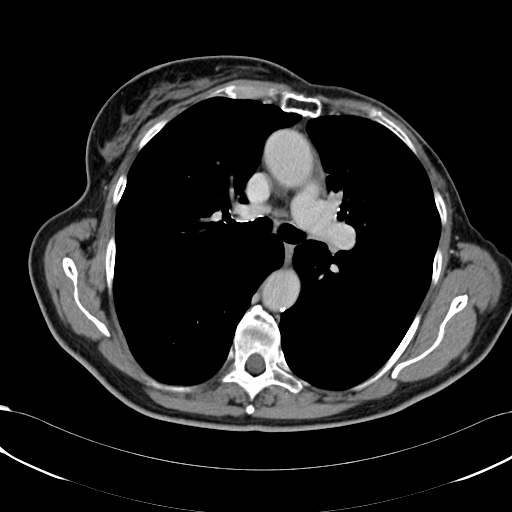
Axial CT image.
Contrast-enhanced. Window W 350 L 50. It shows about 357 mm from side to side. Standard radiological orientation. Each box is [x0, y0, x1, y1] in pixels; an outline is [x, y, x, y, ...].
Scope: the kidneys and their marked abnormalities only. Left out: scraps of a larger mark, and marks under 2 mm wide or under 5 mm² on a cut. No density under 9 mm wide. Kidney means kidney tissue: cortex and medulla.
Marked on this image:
No kidney is on this slice, which lies roughly 19 cm above the level of the kidneys.